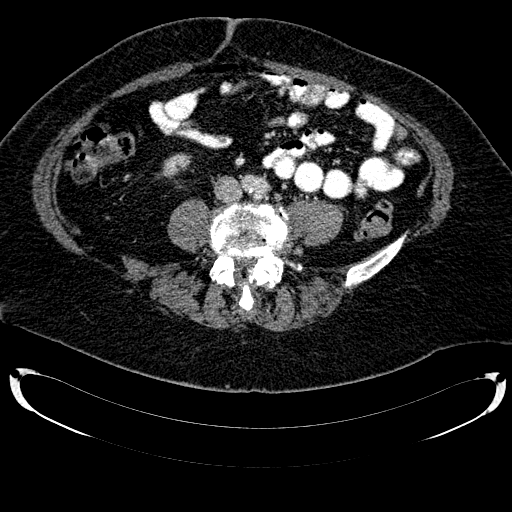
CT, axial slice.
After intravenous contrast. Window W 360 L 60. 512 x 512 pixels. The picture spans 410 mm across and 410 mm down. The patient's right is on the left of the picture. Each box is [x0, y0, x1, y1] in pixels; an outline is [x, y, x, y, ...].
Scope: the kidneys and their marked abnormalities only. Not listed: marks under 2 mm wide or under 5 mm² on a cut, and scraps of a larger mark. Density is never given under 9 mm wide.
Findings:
Right kidney tissue: [162, 154, 191, 176]. The left kidney is not seen on this cut.
The right kidney shows no marked lesion here.